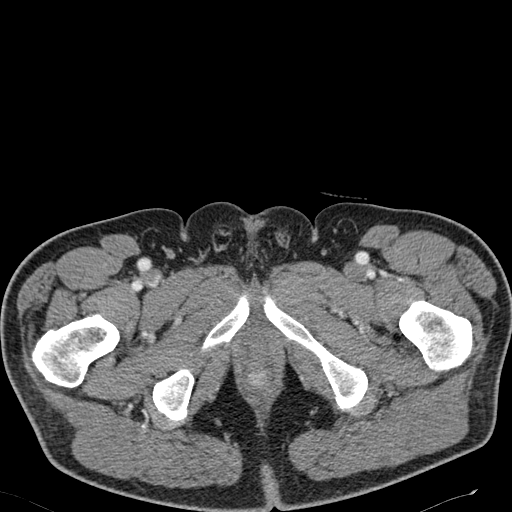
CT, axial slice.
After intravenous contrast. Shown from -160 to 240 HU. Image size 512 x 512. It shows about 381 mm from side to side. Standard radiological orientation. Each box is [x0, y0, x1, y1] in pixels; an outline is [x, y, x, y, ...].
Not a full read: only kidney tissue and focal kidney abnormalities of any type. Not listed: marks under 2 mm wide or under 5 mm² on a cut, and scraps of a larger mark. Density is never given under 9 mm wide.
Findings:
This slice is about 24 cm below the level of the kidneys and shows no kidney.